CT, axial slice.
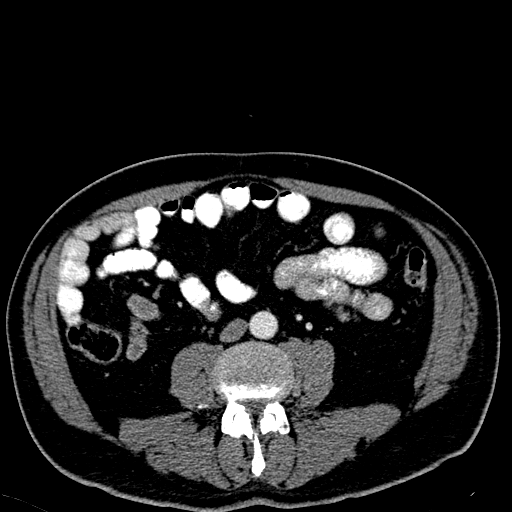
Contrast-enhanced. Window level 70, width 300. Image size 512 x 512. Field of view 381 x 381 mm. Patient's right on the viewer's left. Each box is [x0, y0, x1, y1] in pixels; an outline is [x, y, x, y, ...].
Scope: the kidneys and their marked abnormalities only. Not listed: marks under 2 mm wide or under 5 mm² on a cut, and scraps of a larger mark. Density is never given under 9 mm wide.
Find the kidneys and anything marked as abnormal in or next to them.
This slice is roughly 3 cm below the level of the kidneys and shows no kidney.